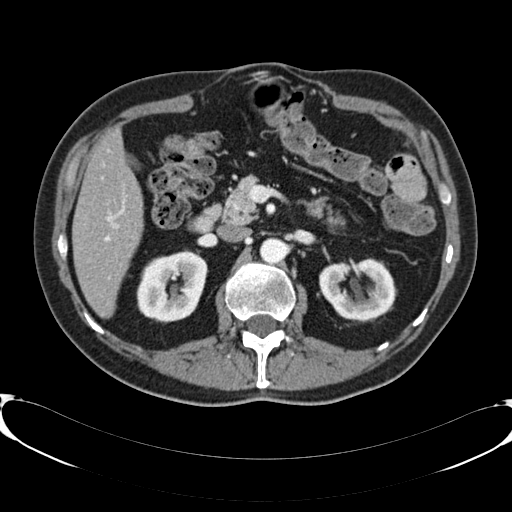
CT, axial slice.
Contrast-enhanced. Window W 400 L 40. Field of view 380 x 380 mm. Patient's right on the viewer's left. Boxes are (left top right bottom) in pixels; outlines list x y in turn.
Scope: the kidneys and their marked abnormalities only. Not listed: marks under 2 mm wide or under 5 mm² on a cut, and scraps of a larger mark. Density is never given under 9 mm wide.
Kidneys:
Right kidney (135 250 209 323). The left renal parenchyma is at (317 257 397 323).
No focal abnormality is marked in either kidney on this image.